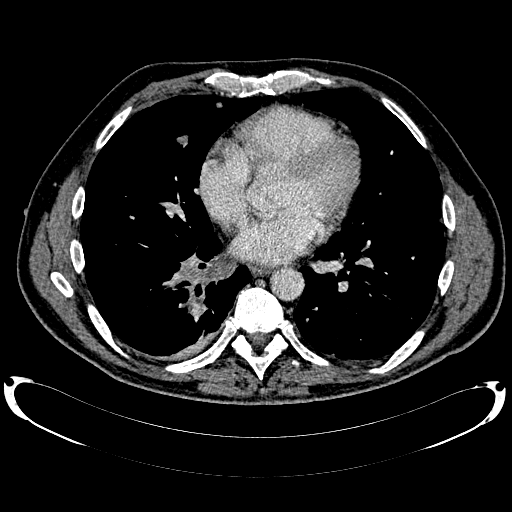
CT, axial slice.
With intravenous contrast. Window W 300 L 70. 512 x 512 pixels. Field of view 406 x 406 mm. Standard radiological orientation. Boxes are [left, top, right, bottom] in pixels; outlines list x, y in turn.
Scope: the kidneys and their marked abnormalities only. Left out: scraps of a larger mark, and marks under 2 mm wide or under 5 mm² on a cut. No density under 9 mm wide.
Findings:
No kidney is on this slice, which lies about 11 cm above the level of the kidneys.